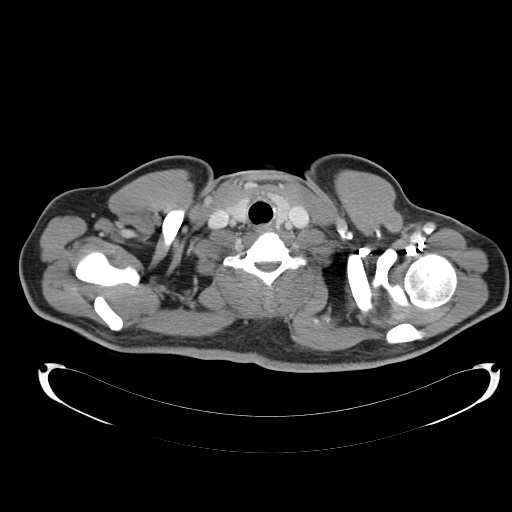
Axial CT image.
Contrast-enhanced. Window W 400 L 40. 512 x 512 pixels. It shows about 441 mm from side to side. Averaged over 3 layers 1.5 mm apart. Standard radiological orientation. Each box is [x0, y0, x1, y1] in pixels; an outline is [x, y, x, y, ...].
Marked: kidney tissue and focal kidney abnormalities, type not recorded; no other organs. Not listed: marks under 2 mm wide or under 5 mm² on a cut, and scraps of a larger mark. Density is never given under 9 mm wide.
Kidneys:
The slice lies above the level of the kidneys, by roughly 26 cm; no kidney tissue is cut.